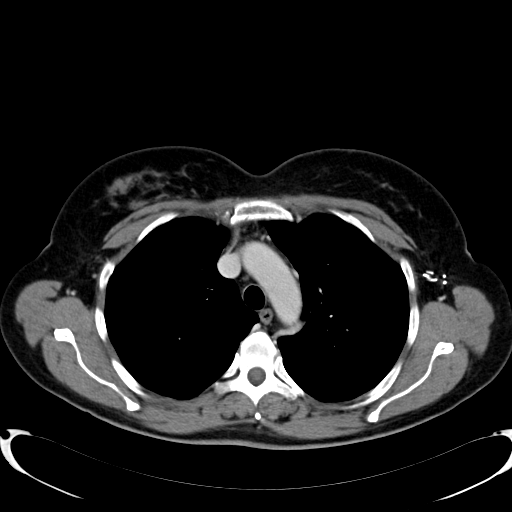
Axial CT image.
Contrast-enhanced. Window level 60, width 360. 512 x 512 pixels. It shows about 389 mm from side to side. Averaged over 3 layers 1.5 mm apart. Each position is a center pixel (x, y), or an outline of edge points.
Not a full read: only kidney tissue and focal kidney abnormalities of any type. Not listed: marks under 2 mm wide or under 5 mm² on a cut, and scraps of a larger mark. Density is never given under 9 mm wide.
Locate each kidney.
No kidney is on this slice, which lies roughly 18 cm above the level of the kidneys.
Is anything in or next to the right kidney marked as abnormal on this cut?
No.
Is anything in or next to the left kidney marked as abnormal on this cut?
No.